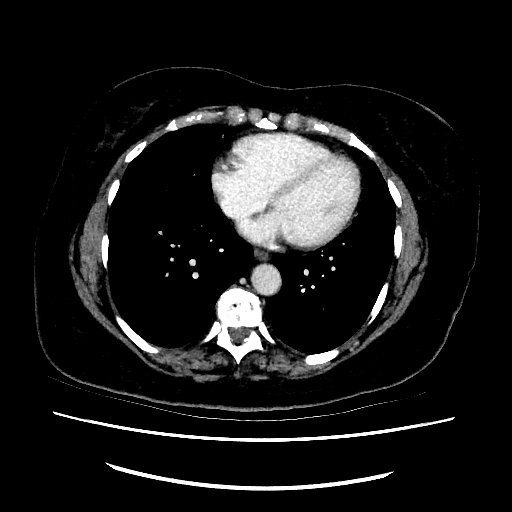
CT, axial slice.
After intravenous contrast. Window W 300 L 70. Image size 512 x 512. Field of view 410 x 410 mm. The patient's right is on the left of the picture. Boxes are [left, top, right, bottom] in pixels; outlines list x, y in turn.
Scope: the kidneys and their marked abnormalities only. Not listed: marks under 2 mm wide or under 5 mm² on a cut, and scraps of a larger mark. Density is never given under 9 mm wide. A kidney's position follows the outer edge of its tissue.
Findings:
This slice is roughly 8 cm above the level of the kidneys and shows no kidney.